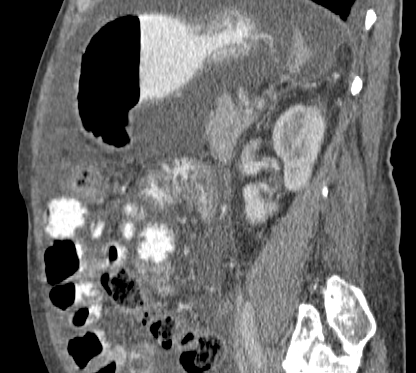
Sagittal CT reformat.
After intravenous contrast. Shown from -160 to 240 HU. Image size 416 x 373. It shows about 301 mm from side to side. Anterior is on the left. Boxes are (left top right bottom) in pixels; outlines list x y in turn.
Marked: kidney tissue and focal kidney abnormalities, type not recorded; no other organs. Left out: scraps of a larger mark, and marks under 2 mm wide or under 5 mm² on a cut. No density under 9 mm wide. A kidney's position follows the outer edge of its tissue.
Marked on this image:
Left kidney tissue: in two parts, outline (249 184 255 184 258 186 267 197 268 201 274 207 274 211 272 213 268 213 263 219 254 219 247 215 247 212 245 209 245 187) and outline (294 106 310 106 313 108 321 116 323 125 320 145 318 148 318 157 316 159 314 170 308 183 308 186 304 190 298 190 293 193 289 193 285 188 285 175 283 165 274 151 273 133 275 126 281 116).
The left kidney shows no marked focal abnormality here.